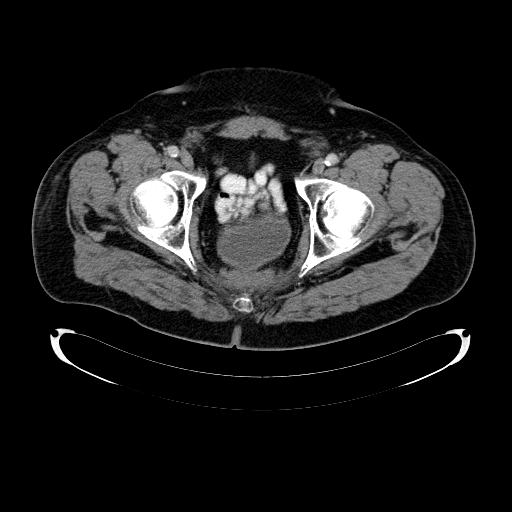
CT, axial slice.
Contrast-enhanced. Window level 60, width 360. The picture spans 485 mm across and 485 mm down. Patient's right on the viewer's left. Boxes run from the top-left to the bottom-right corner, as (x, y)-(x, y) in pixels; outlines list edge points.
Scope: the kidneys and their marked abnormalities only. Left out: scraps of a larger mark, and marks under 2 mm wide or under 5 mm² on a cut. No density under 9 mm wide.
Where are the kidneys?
This slice is about 15 cm below the level of the kidneys and shows no kidney.
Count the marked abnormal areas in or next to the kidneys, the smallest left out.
None.